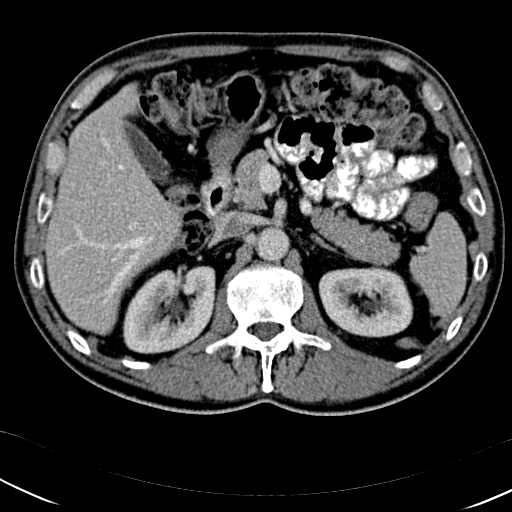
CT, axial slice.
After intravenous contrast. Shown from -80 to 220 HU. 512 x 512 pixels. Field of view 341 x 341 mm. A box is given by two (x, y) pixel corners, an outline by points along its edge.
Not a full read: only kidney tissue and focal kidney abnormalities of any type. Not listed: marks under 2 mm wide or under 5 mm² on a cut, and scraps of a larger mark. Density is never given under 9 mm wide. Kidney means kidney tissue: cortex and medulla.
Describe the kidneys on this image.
Right kidney tissue: (121, 265)-(218, 356). The left renal parenchyma is at (316, 265)-(415, 339).
No focal abnormality is marked in either kidney on this image.